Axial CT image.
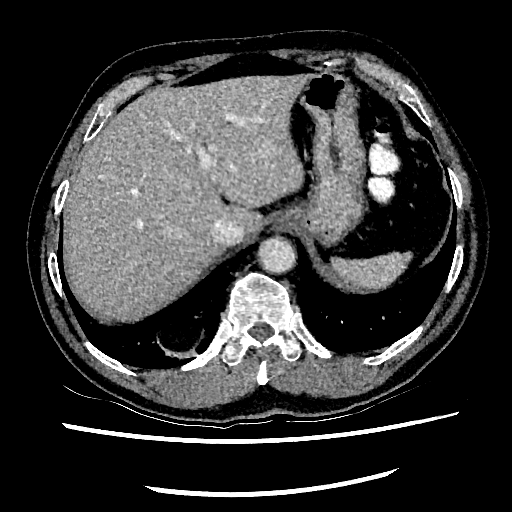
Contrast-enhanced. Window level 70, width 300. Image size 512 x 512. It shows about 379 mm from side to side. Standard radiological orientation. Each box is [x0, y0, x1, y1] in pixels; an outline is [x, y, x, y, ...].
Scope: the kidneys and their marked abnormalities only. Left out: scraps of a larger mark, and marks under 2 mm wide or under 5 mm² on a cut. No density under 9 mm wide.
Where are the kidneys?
The slice lies above the level of the kidneys, by roughly 4 cm; no kidney tissue is cut.
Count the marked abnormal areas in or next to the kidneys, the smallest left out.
None.